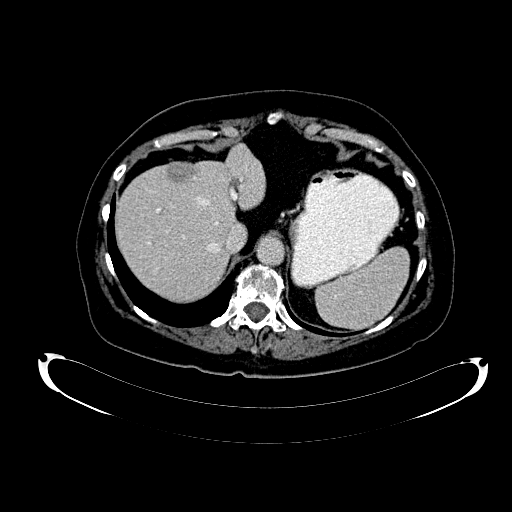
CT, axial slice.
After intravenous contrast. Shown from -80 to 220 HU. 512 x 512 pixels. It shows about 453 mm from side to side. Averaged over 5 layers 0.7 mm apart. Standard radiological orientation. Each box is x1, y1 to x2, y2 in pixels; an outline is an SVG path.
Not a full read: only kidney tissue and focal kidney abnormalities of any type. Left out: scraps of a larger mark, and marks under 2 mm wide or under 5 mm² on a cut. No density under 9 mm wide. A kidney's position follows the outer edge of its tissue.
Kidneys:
The slice lies above the level of the kidneys, by roughly 3 cm; no kidney tissue is cut.